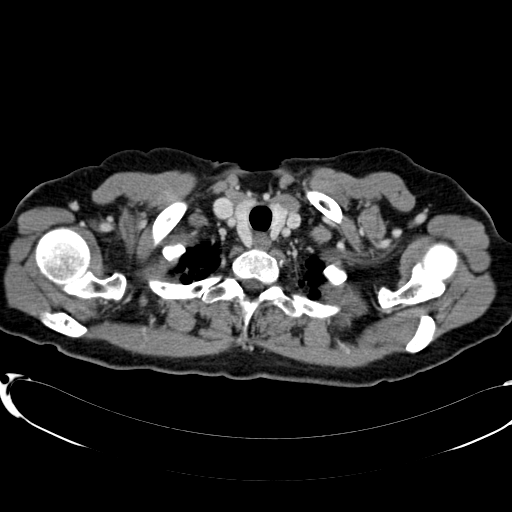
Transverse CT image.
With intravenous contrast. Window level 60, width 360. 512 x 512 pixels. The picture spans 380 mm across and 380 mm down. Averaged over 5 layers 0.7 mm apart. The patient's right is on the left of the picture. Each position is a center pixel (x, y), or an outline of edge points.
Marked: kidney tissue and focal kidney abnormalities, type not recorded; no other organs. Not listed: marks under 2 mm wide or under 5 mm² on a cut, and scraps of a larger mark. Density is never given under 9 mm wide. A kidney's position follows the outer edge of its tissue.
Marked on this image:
The slice lies above the level of the kidneys, by about 29 cm; no kidney tissue is cut.